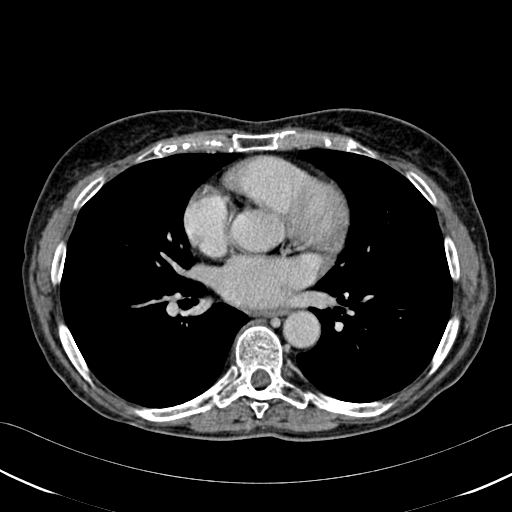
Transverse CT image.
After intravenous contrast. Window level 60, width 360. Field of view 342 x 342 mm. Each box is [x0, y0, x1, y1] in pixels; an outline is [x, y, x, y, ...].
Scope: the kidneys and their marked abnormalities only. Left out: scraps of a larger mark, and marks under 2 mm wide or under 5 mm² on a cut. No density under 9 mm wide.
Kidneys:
The slice lies above the level of the kidneys, by about 12 cm; no kidney tissue is cut.